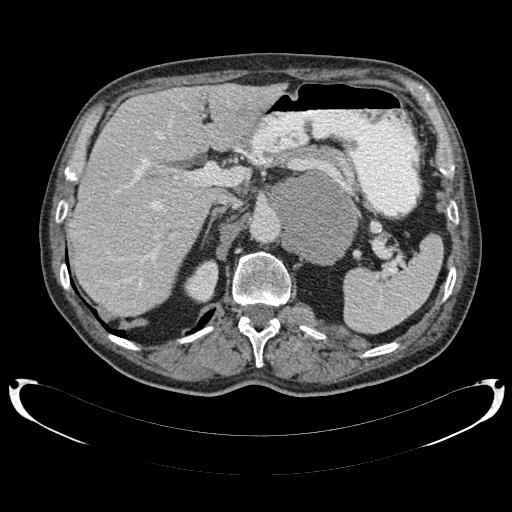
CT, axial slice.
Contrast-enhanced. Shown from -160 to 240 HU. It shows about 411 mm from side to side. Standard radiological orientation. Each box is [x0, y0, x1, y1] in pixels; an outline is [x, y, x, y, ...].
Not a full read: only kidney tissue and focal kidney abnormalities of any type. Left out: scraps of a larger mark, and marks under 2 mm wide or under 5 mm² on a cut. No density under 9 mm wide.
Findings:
Right kidney [183, 260, 221, 303]. No left kidney on this image.
No focal abnormality is marked in the right kidney on this image.